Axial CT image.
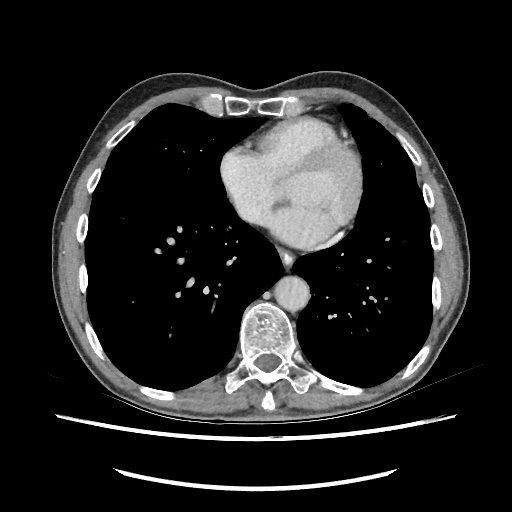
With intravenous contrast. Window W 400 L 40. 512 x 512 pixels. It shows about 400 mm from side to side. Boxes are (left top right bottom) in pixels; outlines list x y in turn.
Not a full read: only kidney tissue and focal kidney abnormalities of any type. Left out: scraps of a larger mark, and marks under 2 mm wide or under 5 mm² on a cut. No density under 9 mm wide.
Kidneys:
This slice is about 7 cm above the level of the kidneys and shows no kidney.